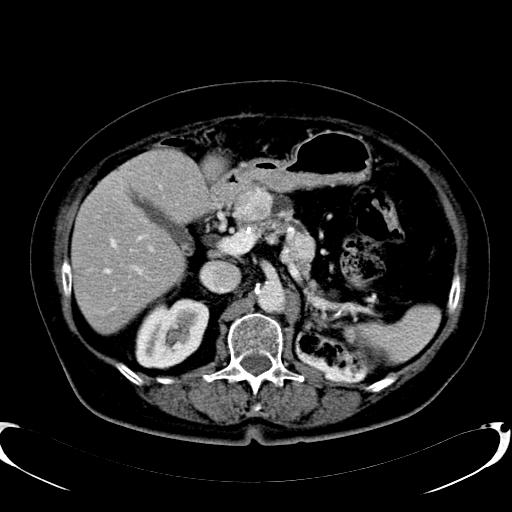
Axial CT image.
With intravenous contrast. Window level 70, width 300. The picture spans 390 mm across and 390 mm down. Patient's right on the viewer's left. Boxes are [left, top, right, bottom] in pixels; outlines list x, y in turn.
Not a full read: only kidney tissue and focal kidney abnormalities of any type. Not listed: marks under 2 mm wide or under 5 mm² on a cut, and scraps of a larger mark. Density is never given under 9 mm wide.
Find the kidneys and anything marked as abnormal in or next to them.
Right kidney tissue: outline [184, 299, 188, 299, 189, 301, 202, 303, 209, 312, 208, 323, 206, 330, 203, 333, 200, 347, 196, 351, 191, 353, 189, 356, 187, 356, 179, 364, 168, 366, 167, 368, 146, 368, 145, 366, 140, 365, 137, 358, 137, 340, 140, 327, 142, 326, 144, 320, 156, 307, 164, 305, 168, 309, 170, 309, 177, 302, 183, 301]; the slice crosses its upper pole. There is no left kidney.
No focal abnormality is marked in the right kidney on this image.